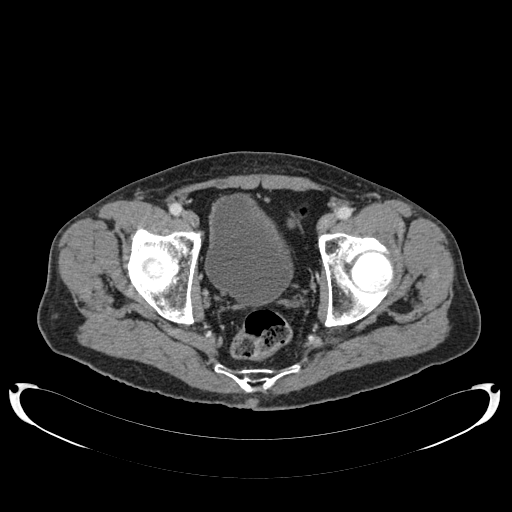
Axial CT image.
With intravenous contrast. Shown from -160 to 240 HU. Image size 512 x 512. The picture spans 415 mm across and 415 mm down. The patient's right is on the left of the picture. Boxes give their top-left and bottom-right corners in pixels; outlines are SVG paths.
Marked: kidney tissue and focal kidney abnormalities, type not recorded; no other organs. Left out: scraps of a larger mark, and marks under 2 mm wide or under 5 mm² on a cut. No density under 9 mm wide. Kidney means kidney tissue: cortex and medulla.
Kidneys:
The slice lies below the level of the kidneys, by roughly 16 cm; no kidney tissue is cut.